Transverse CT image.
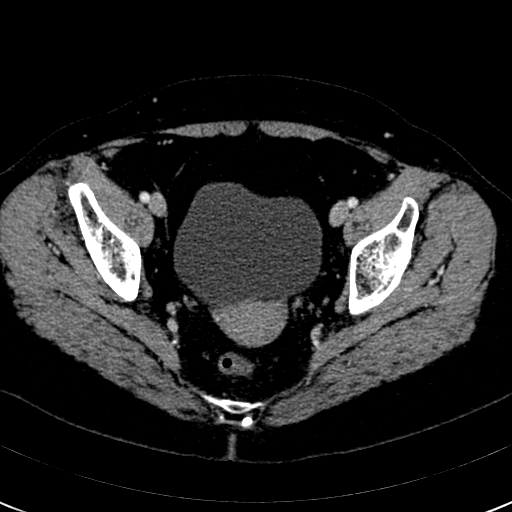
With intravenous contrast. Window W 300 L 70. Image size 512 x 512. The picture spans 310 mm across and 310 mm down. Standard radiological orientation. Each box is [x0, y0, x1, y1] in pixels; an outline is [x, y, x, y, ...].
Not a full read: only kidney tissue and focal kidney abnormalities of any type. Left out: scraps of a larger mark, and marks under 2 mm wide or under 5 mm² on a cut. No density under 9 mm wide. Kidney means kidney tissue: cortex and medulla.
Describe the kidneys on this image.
No kidney is on this slice, which lies about 16 cm below the level of the kidneys.